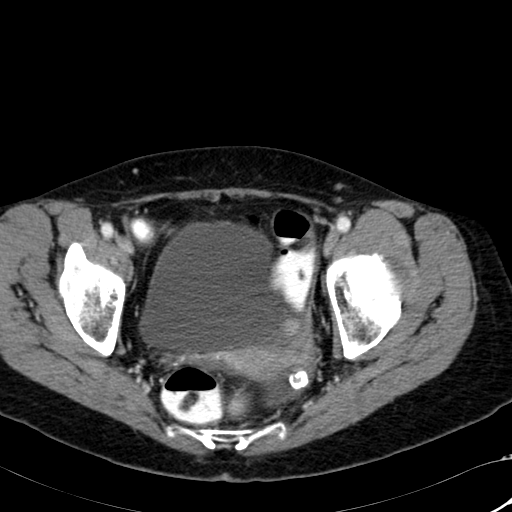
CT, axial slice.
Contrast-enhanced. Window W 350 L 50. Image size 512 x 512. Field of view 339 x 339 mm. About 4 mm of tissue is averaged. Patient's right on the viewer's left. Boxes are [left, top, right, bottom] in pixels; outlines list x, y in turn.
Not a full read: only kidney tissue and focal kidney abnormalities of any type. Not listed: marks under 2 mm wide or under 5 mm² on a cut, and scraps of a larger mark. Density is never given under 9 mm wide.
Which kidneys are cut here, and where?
No kidney is on this slice, which lies about 14 cm below the level of the kidney.
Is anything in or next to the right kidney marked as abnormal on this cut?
No.
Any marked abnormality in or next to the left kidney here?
No.